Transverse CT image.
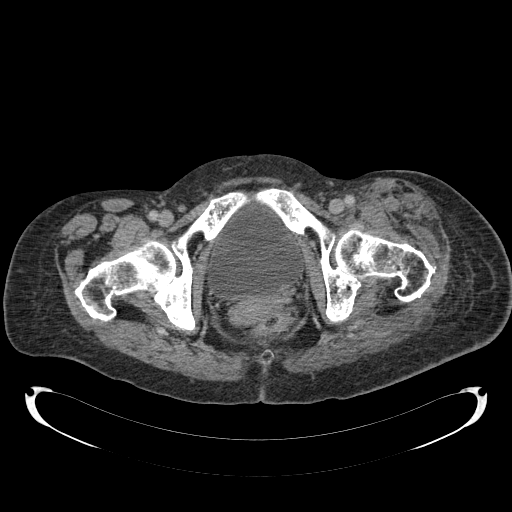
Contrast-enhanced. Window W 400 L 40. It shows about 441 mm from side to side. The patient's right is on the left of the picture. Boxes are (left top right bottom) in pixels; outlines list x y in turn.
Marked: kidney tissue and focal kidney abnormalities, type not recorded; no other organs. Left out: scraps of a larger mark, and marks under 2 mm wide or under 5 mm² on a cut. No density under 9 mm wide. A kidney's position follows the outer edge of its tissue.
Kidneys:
No kidney is on this slice, which lies about 13 cm below the level of the kidneys.